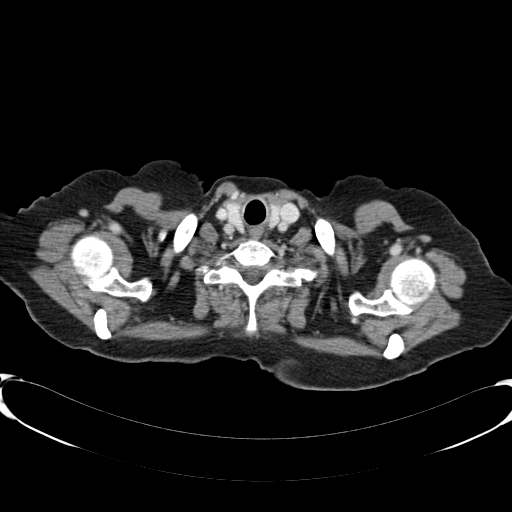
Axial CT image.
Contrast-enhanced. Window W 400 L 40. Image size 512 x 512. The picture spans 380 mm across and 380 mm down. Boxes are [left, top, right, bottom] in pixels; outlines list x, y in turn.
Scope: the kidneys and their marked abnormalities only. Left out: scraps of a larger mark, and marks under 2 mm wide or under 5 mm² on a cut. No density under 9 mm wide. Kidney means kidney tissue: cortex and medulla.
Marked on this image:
The slice lies above the level of the kidney, by about 30 cm; no kidney tissue is cut.